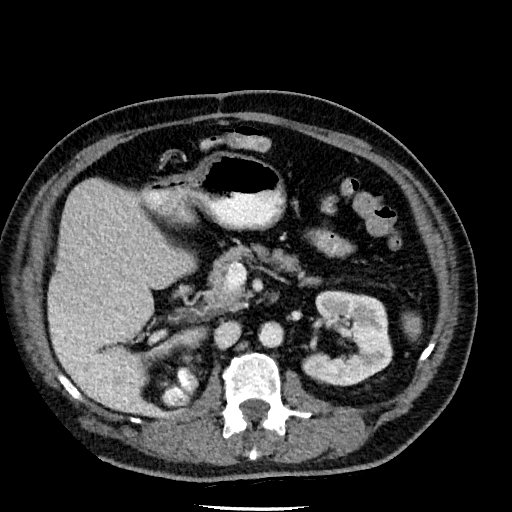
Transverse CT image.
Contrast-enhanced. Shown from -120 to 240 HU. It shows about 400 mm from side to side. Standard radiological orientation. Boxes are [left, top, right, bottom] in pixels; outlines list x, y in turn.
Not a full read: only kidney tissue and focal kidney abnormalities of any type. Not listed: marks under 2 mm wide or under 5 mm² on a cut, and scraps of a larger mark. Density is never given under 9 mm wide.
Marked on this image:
The right renal fossa holds no kidney. Left kidney [302, 290, 393, 386]; the slice crosses its interpolar region.
No focal abnormality is recorded in the left kidney on this cut.